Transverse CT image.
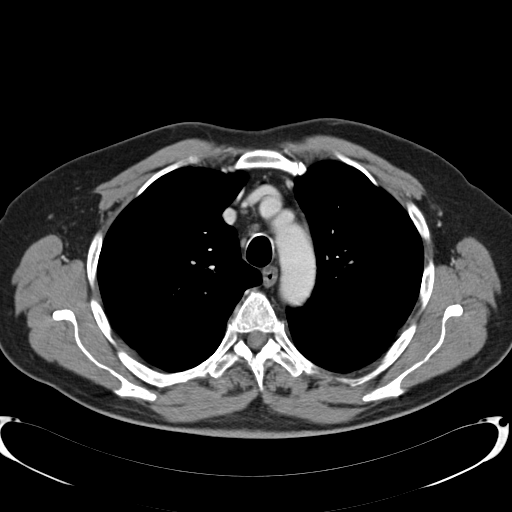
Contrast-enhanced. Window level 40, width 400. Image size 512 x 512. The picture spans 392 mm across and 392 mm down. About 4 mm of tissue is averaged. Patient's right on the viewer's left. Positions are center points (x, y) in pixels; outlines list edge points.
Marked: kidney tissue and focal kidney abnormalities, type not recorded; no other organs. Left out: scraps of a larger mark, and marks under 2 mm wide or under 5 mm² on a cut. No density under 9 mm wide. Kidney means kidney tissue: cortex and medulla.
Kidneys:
No kidney is on this slice, which lies about 20 cm above the level of the kidneys.